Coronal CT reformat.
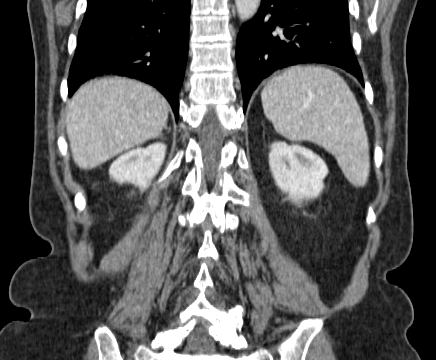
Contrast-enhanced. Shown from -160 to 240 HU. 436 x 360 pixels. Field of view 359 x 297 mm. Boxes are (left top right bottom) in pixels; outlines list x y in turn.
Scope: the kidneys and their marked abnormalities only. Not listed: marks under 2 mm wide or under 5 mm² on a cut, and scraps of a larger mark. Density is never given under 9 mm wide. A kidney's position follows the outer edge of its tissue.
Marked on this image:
Right kidney tissue: outline (158 142 165 146 165 154 163 156 161 164 157 168 159 172 156 175 156 178 150 180 148 182 149 185 145 189 138 189 137 186 139 185 135 183 121 184 119 182 116 182 111 177 110 168 118 158 128 151 131 151 138 147 147 147). Left kidney tissue: outline (276 142 283 142 288 146 304 146 316 153 326 164 327 175 323 180 323 189 317 196 302 198 300 200 292 200 290 196 277 185 270 166 271 146).
No focal abnormality is marked in either kidney on this image.